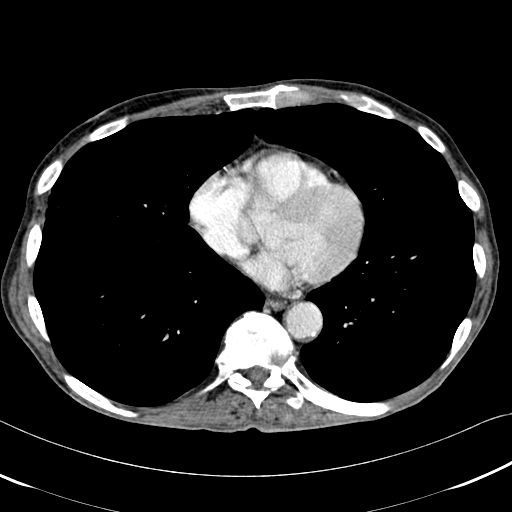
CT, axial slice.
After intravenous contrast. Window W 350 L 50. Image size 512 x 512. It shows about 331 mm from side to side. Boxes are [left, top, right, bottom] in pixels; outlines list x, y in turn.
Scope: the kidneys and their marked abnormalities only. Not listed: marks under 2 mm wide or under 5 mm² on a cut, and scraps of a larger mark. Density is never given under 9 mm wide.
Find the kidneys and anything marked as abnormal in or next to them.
No kidney is on this slice, which lies roughly 6 cm above the level of the kidneys.